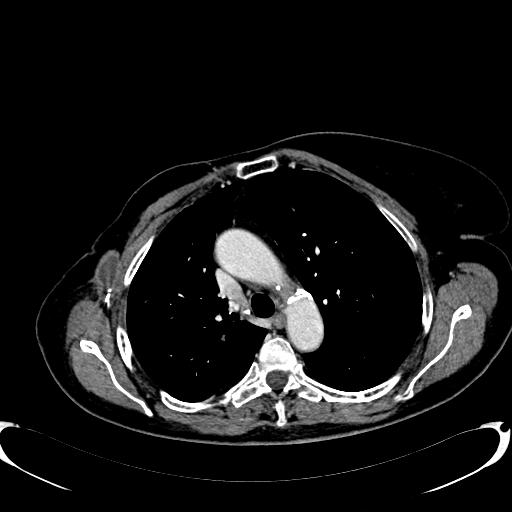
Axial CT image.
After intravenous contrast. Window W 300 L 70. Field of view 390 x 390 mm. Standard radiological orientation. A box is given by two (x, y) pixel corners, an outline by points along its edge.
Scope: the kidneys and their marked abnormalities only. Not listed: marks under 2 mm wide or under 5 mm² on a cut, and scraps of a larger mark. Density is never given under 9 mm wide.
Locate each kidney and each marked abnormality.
This slice is roughly 19 cm above the level of the kidney and shows no kidney.